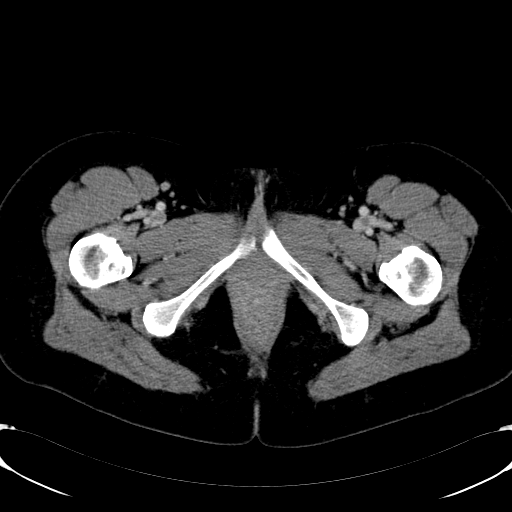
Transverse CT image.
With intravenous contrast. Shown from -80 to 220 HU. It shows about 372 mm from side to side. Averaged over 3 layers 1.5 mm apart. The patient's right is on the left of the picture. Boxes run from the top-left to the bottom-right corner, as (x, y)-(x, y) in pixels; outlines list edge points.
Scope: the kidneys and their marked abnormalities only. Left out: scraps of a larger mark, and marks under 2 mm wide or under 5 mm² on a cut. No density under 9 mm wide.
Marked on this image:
No kidney is on this slice, which lies roughly 20 cm below the level of the kidneys.